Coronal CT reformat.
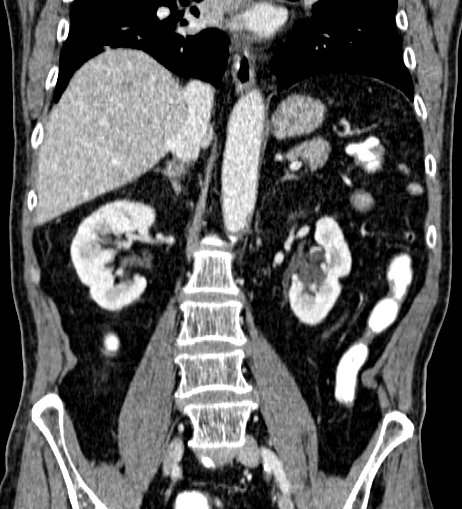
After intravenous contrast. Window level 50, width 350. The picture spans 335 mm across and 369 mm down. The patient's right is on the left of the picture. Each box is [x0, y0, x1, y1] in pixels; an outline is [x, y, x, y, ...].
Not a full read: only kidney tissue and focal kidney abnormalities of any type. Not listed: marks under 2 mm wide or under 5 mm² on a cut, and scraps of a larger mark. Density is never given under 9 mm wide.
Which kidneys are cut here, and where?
Right kidney tissue: outline [117, 201, 142, 203, 148, 207, 151, 207, 154, 211, 155, 220, 153, 227, 148, 230, 138, 228, 130, 234, 124, 234, 118, 237, 110, 236, 108, 238, 107, 244, 105, 245, 107, 248, 111, 249, 108, 270, 112, 275, 114, 282, 118, 284, 124, 279, 132, 279, 137, 275, 146, 279, 146, 286, 137, 300, 135, 300, 132, 304, 128, 304, 124, 308, 113, 311, 107, 308, 103, 308, 100, 304, 93, 300, 91, 296, 91, 289, 81, 280, 72, 261, 70, 255, 70, 246, 77, 234, 78, 228, 84, 222, 85, 219, 87, 219, 96, 211, 98, 211, 100, 207, 104, 207, 108, 203, 115, 203]. Left kidney tissue: outline [323, 217, 330, 217, 335, 220, 335, 222, 342, 230, 344, 239, 347, 242, 347, 245, 350, 250, 351, 269, 349, 275, 344, 277, 340, 281, 342, 291, 338, 297, 338, 300, 332, 307, 328, 315, 324, 318, 324, 320, 317, 325, 304, 325, 295, 315, 289, 304, 288, 288, 291, 286, 300, 286, 307, 292, 314, 292, 318, 288, 321, 280, 324, 278, 327, 272, 328, 264, 325, 261, 325, 250, 322, 246, 317, 244, 315, 240, 315, 224, 318, 220].
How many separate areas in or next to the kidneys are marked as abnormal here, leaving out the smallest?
None.
No focal abnormality is marked in either kidney on this image.